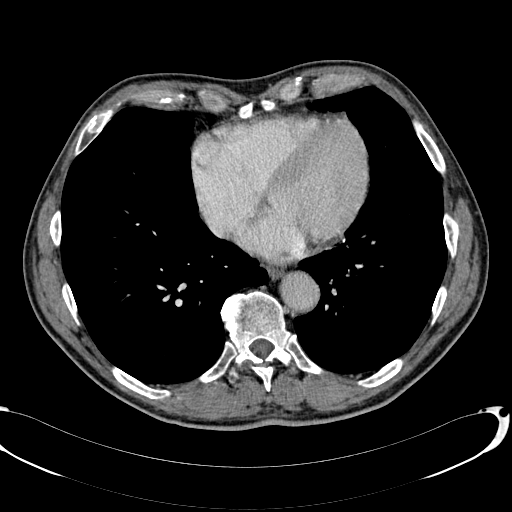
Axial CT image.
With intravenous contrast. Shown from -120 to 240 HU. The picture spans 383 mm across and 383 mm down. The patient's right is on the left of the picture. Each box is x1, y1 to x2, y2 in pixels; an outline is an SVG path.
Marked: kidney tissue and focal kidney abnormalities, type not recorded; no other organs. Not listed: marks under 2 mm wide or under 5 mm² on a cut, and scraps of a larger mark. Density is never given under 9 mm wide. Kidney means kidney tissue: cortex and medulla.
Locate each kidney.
The slice lies above the level of the kidneys, by about 9 cm; no kidney tissue is cut.
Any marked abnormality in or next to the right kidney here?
No.
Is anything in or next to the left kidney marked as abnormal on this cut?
No.